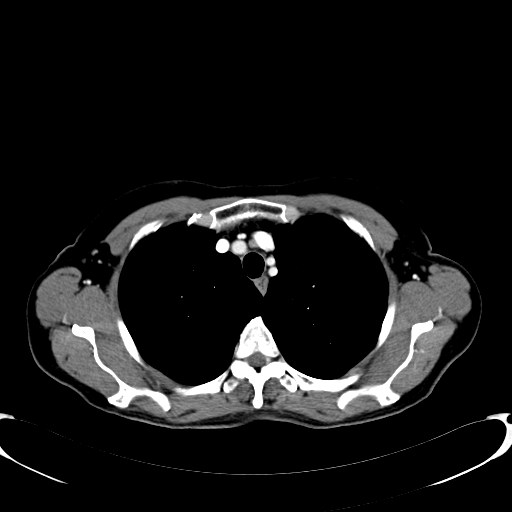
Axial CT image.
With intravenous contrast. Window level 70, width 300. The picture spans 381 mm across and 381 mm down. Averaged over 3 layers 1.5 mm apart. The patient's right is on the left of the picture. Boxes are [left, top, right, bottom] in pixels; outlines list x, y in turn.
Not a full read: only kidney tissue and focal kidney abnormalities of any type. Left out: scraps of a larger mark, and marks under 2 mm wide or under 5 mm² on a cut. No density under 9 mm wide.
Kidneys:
The slice lies above the level of the kidneys, by roughly 23 cm; no kidney tissue is cut.